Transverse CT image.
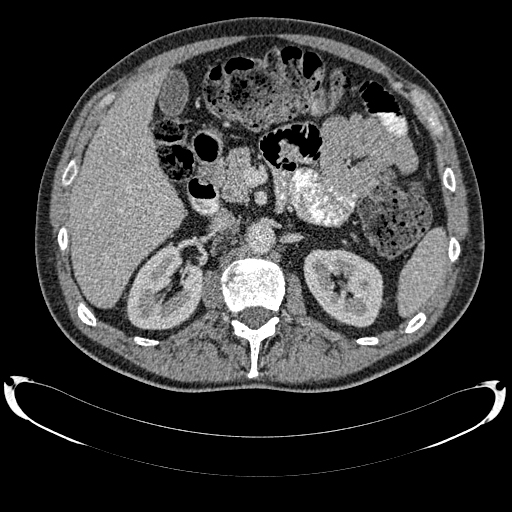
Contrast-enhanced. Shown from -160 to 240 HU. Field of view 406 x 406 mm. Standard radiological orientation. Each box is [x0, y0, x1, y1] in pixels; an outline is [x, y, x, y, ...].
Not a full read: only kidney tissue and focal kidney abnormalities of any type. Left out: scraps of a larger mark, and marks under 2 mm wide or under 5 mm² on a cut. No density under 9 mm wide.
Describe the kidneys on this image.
The right renal parenchyma is at [126, 245, 206, 331], at the level of its middle third. Left kidney tissue: [302, 247, 385, 328].
No lesion is recorded in either kidney on this cut.